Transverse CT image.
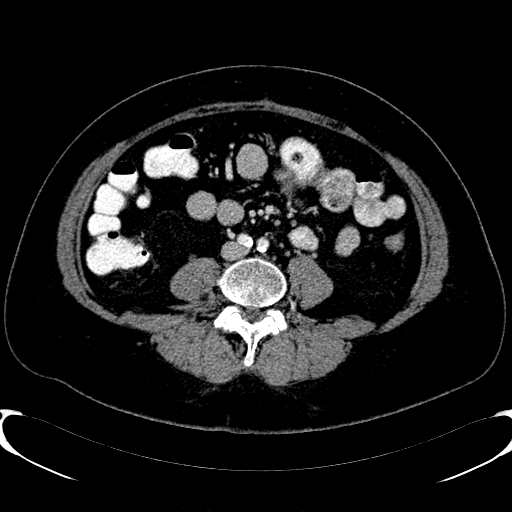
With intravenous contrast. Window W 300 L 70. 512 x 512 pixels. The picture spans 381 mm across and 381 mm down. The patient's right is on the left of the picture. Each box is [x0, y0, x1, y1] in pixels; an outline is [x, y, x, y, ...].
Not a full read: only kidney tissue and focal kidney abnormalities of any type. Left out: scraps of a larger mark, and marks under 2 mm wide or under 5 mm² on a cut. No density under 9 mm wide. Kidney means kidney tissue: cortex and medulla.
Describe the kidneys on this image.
The slice lies below the level of the kidneys, by less than 3 cm; no kidney tissue is cut.